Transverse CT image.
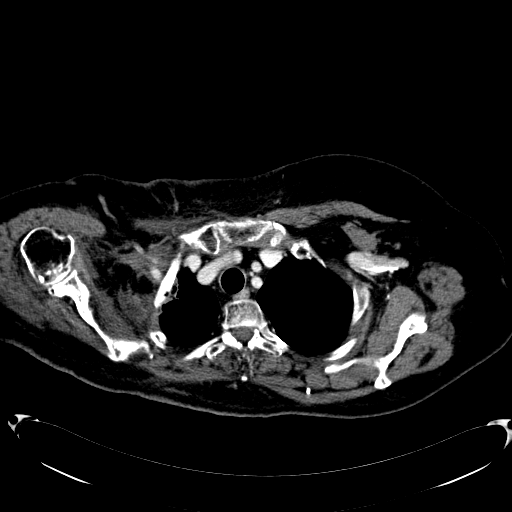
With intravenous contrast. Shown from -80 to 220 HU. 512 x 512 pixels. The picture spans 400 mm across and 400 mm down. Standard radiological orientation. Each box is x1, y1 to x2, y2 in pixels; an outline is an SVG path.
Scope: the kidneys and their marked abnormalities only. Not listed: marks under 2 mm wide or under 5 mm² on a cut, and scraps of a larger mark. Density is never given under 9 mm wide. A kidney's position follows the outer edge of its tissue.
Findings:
No kidney is on this slice, which lies roughly 23 cm above the level of the kidneys.